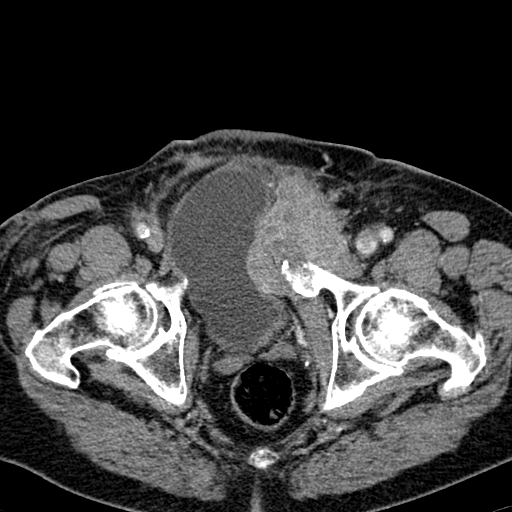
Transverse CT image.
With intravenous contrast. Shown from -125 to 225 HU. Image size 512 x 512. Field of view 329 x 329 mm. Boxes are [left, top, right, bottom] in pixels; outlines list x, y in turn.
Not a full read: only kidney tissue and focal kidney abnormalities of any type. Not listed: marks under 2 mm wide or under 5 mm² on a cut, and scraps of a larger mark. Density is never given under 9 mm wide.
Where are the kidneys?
This slice is roughly 16 cm below the level of the kidneys and shows no kidney.
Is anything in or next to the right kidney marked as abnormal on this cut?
No.
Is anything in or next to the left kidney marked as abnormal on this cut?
No.